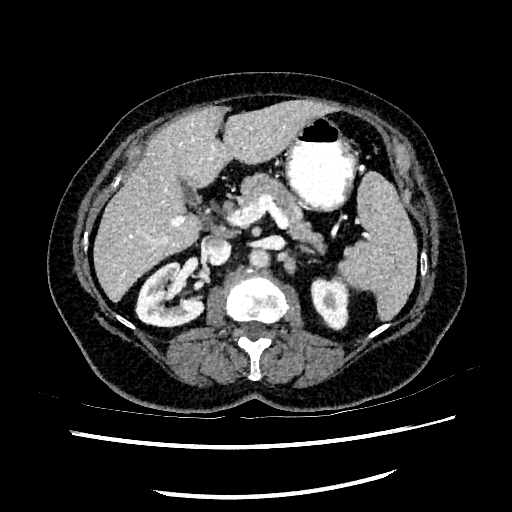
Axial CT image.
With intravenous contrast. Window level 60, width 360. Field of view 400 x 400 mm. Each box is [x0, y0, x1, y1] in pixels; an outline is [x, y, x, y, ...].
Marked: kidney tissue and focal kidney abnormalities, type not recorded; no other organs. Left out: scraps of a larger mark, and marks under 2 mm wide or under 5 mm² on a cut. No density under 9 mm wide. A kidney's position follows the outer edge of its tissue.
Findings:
The right renal parenchyma is at [134, 260, 204, 329], at the level of its middle third. Left kidney [309, 278, 350, 331], cut through its upper third.
No focal abnormality is marked in either kidney on this image.